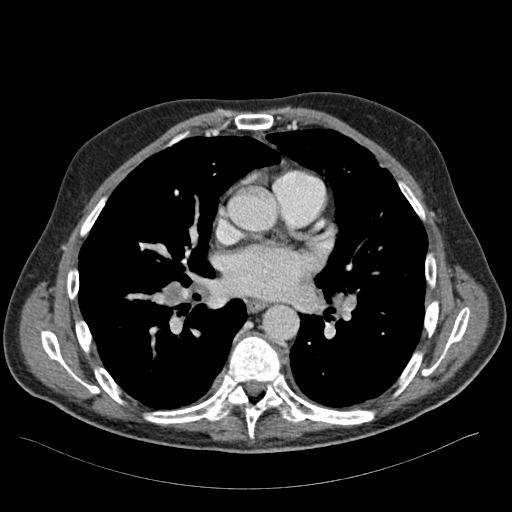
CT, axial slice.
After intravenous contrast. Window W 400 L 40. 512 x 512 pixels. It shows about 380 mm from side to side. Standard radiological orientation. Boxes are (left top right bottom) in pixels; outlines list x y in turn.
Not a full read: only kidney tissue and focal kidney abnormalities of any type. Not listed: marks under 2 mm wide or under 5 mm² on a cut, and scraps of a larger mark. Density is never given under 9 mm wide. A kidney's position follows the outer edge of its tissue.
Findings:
This slice is roughly 13 cm above the level of the kidneys and shows no kidney.